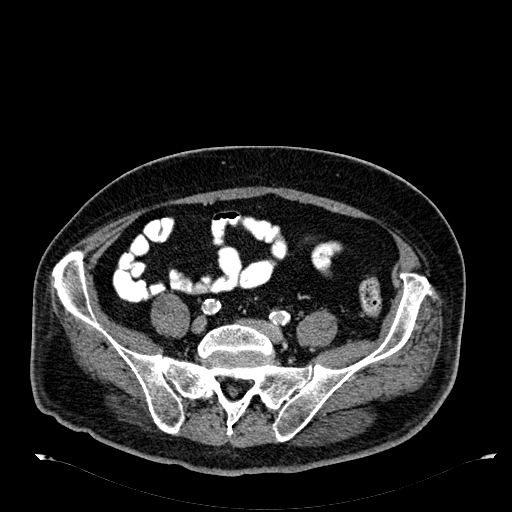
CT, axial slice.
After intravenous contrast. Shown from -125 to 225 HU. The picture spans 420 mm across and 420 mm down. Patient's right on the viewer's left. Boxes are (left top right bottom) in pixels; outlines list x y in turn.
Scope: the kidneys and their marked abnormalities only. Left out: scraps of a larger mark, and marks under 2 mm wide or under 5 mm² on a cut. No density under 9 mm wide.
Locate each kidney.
No kidney is on this slice, which lies about 9 cm below the level of the kidneys.
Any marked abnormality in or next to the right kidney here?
No.
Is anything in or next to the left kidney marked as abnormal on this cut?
No.